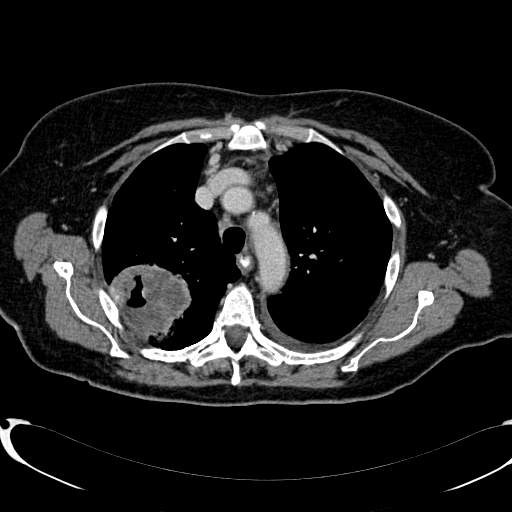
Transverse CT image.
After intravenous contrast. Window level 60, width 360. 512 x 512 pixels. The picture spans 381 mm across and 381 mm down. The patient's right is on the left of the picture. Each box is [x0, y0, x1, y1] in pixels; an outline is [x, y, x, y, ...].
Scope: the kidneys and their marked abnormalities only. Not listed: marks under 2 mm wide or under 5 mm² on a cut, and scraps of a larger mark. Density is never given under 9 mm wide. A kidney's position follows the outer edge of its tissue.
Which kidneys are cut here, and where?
The slice lies above the level of the kidneys, by about 19 cm; no kidney tissue is cut.
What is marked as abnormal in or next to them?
None.